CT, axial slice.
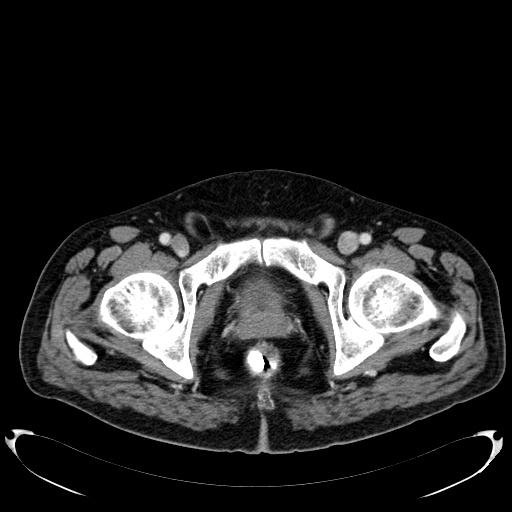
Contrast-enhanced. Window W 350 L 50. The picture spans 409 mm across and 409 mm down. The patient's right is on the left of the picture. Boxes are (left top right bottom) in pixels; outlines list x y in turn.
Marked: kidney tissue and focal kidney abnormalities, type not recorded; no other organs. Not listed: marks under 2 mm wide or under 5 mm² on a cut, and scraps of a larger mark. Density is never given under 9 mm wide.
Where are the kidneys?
The slice lies below the level of the kidneys, by about 19 cm; no kidney tissue is cut.
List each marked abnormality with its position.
None.